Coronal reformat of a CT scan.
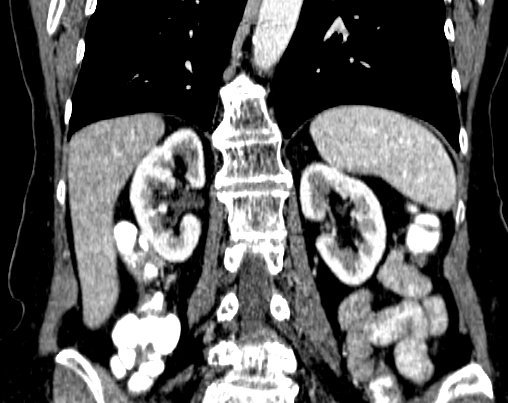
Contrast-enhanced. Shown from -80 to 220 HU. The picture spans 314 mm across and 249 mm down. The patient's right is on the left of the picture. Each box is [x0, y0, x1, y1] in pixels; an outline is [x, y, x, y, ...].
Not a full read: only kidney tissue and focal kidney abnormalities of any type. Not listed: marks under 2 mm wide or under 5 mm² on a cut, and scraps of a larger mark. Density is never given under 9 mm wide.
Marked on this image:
Right kidney tissue: [128, 127, 207, 264]. Left kidney tissue: [299, 161, 388, 289].
No abnormality is recorded in either kidney on this cut.